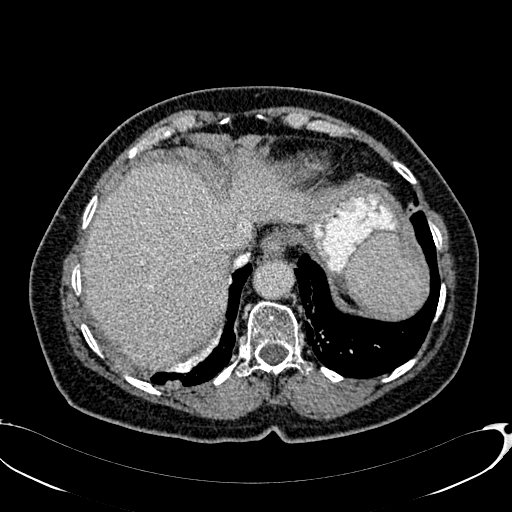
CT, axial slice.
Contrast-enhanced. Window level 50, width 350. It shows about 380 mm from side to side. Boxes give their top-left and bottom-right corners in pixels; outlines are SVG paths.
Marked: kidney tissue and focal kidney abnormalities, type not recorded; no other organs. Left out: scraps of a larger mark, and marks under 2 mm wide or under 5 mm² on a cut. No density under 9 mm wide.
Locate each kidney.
The slice lies above the level of the kidneys, by roughly 5 cm; no kidney tissue is cut.
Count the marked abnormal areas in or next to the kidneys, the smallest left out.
None.